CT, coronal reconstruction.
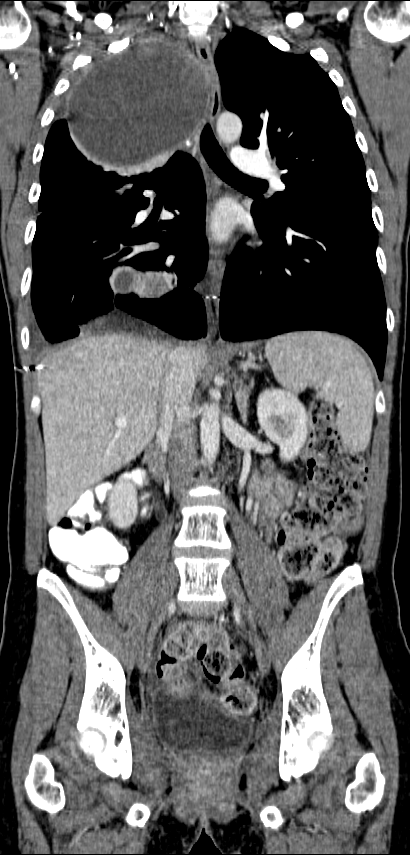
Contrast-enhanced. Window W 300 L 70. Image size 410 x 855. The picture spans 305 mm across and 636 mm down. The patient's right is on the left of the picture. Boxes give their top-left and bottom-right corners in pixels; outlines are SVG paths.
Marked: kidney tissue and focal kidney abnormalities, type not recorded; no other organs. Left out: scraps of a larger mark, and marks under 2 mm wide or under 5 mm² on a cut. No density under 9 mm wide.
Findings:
Right kidney x1=108 y1=482 x2=140 y2=528. Left kidney tissue: x1=257 y1=389 x2=309 y2=462.
No abnormality is recorded in either kidney on this cut.